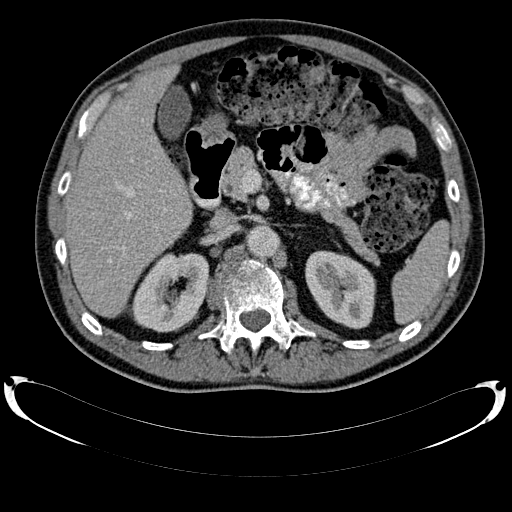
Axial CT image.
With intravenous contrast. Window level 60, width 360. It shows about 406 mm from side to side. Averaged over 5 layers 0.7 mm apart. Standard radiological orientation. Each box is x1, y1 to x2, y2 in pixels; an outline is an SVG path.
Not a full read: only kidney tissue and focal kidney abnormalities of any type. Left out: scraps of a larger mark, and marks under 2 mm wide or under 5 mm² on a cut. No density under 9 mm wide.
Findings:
Right kidney tissue: x1=131 y1=252 x2=211 y2=334. The left renal parenchyma is at x1=304 y1=249 x2=376 y2=331, cut through its upper pole.
No focal abnormality is marked in either kidney on this image.